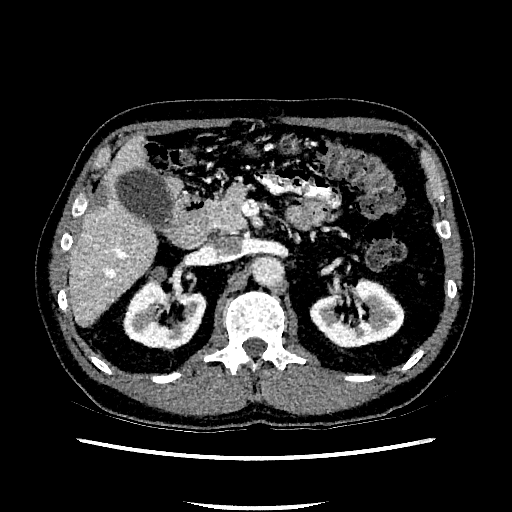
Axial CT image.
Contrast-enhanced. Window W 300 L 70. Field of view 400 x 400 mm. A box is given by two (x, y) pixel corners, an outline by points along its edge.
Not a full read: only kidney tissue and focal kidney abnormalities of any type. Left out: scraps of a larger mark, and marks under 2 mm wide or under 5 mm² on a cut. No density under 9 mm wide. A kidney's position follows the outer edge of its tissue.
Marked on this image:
The right renal parenchyma is at (122, 280)-(208, 351). The left renal parenchyma is at (309, 277)-(405, 349).
- 17 by 13 mm abnormality of the right kidney, anterior part, at (146, 265)-(168, 286); average density 45 HU, hypodense to the adjacent parenchyma (190 HU).
No focal abnormality is marked in the left kidney on this image.